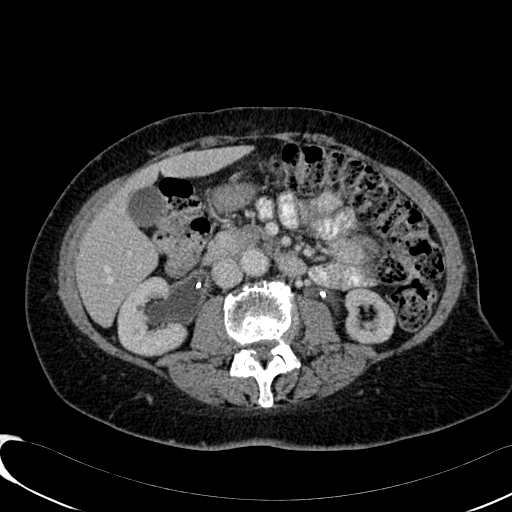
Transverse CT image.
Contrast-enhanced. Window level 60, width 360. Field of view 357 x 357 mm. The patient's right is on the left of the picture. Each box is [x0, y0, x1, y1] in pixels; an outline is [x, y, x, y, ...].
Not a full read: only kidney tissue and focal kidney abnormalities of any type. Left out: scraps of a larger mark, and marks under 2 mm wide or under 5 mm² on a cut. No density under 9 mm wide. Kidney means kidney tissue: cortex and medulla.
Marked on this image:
The right renal parenchyma is at [116, 275, 187, 358]. Left kidney tissue: [344, 286, 398, 346].
No focal abnormality is marked in either kidney on this image.